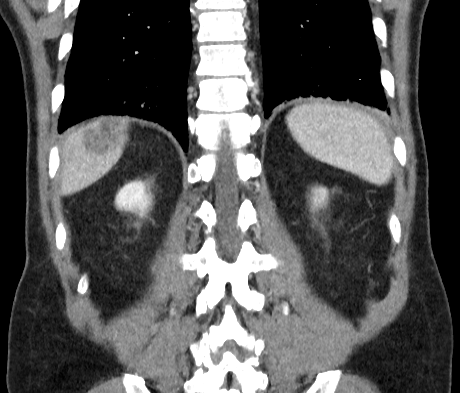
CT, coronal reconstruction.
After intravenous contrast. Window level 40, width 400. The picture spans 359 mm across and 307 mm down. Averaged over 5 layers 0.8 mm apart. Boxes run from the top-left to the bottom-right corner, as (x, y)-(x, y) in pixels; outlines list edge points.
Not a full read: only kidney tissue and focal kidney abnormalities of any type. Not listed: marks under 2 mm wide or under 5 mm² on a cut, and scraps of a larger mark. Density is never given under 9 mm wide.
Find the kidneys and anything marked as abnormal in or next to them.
Right kidney (114, 180)-(152, 219). Left kidney (311, 186)-(329, 208).
No focal abnormality is marked in either kidney on this image.